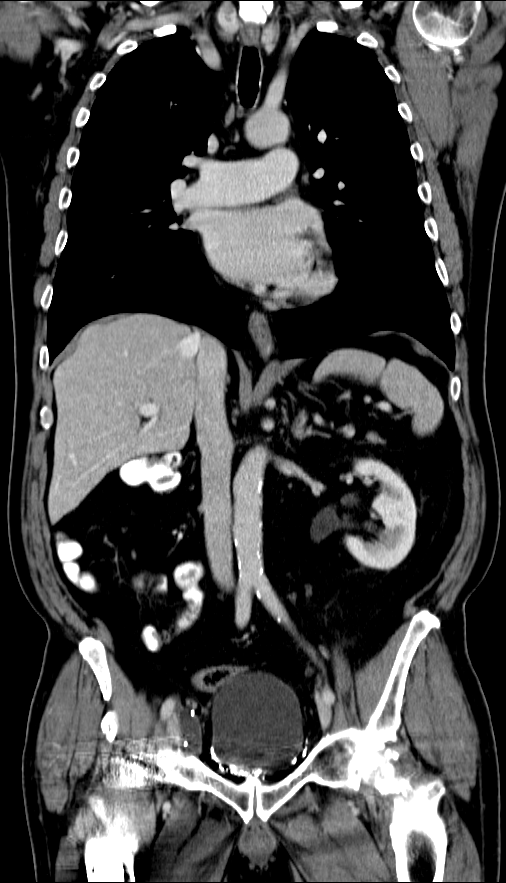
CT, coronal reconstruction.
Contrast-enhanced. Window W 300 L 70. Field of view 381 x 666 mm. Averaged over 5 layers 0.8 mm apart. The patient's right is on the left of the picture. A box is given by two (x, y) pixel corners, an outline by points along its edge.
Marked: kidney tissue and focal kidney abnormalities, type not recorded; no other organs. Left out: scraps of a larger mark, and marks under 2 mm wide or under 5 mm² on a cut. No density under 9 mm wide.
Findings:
The right kidney is absent. Left kidney (343, 457)-(418, 573).
The left kidney shows no marked focal abnormality here.